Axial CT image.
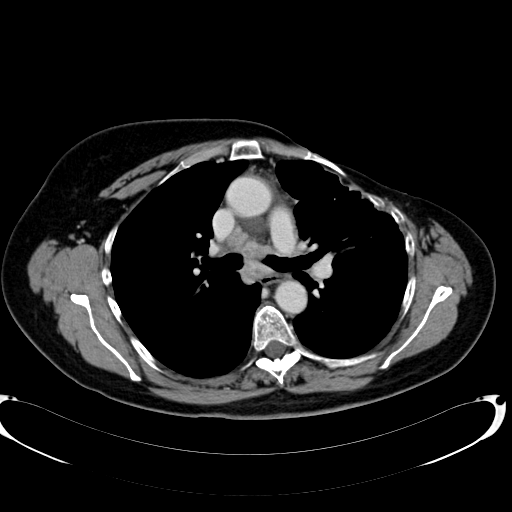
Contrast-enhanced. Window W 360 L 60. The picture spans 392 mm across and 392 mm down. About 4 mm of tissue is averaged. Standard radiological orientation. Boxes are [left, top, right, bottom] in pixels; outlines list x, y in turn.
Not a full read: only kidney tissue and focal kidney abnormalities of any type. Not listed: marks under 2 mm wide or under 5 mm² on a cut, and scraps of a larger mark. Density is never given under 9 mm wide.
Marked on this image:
No kidney is on this slice, which lies roughly 17 cm above the level of the kidneys.